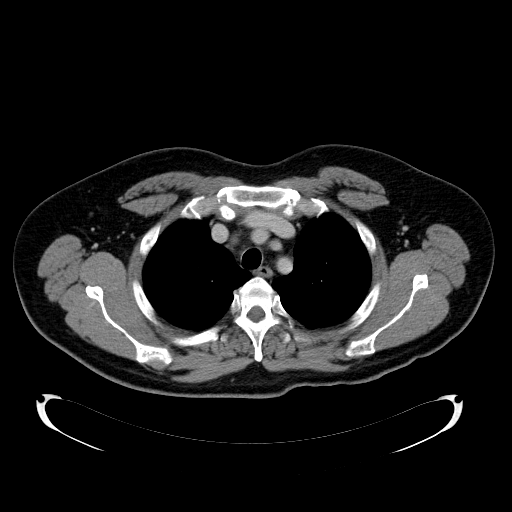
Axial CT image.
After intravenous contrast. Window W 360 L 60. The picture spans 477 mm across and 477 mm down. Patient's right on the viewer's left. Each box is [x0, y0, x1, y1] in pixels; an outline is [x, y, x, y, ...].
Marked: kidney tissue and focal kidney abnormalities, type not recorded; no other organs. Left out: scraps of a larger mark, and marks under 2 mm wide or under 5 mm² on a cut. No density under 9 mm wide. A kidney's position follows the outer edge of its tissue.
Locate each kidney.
This slice is about 21 cm above the level of the kidneys and shows no kidney.
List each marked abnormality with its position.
None.